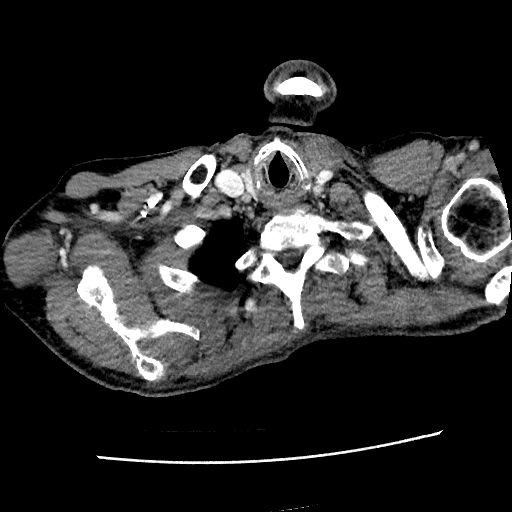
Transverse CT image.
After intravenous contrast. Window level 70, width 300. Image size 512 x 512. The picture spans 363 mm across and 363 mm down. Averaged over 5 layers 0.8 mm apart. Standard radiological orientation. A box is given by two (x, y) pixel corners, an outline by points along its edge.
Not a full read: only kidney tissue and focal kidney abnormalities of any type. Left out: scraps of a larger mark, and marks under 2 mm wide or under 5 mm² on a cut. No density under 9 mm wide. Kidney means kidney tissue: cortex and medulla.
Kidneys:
This slice is roughly 22 cm above the level of the kidneys and shows no kidney.